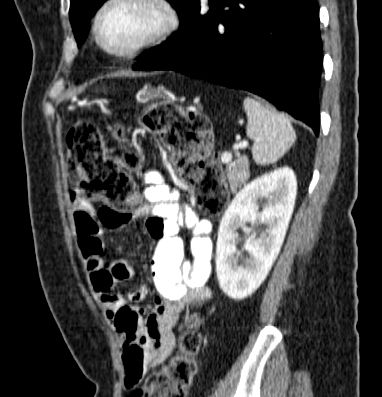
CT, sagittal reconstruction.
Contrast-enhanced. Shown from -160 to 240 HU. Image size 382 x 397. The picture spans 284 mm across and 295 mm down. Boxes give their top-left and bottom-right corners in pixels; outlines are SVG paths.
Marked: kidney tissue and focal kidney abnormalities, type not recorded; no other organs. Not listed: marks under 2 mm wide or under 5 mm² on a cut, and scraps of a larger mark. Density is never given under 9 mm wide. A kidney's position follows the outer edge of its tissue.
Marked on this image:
Left kidney tissue: x1=213 y1=165 x2=299 y2=302.
No focal abnormality is marked in the left kidney on this image.